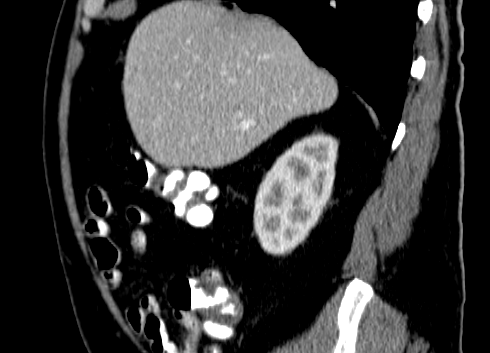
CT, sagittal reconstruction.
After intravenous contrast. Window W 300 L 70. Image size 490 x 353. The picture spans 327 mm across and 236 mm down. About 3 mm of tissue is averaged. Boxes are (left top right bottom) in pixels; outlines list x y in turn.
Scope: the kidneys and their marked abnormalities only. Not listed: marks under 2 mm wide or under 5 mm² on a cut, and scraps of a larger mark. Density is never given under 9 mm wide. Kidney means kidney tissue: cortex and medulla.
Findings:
Right kidney tissue: outline (315 133 331 135 337 141 338 144 335 164 335 181 330 200 321 213 317 224 314 226 302 243 292 251 284 255 269 254 261 246 254 229 254 208 258 189 264 176 272 167 278 157 300 139).
The right kidney shows no marked focal lesion here.